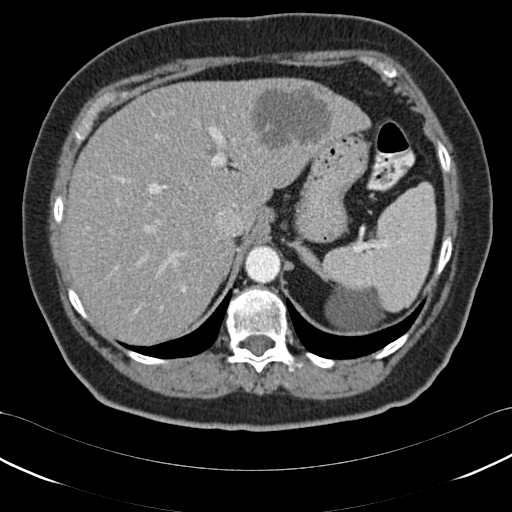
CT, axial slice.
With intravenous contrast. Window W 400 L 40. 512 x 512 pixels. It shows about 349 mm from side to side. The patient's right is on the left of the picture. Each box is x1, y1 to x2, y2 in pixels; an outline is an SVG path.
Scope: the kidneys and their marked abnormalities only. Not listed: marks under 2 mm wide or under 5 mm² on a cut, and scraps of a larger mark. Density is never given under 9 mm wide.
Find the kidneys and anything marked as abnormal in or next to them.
No right kidney on this image. On the left, this cut meets only the focal abnormality; it joins the kidney tissue on other slices.
Focal abnormality of the left kidney, 40 by 32 mm, outline M370 287L375 290L381 302L383 310V317L376 324L369 328L361 330L345 331L335 328L327 321L325 317V307L335 291L341 288L357 290Z; average density 5 HU, close to water in density.